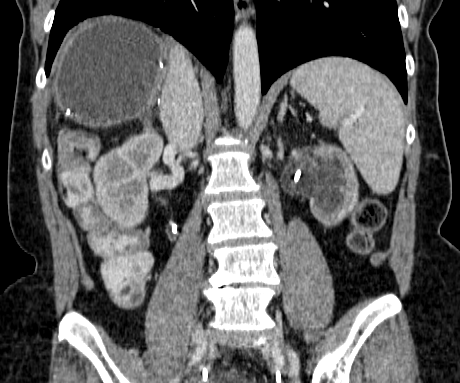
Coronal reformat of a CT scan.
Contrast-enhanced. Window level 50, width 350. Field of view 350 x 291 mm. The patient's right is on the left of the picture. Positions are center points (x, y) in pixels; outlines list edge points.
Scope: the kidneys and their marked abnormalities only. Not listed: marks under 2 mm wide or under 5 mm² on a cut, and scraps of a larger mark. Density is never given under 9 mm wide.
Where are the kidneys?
Right kidney tissue: outline (138, 134) (155, 134) (158, 136) (162, 143) (162, 152) (161, 156) (157, 160) (158, 160) (144, 175) (145, 179) (143, 180) (145, 182) (143, 184) (147, 188) (148, 199) (145, 204) (141, 222) (131, 229) (128, 229) (111, 221) (99, 203) (94, 188) (97, 186) (97, 185) (95, 182) (93, 170) (96, 167) (101, 156) (106, 154) (110, 150) (117, 148) (128, 140) (134, 138). Left kidney tissue: outline (320, 144) (332, 144) (342, 150) (350, 160) (355, 175) (359, 180) (358, 198) (351, 213) (339, 225) (336, 225) (334, 227) (325, 227) (321, 225) (318, 220) (314, 217) (311, 211) (310, 202) (315, 201) (323, 211) (334, 211) (341, 202) (341, 186) (344, 182) (341, 176) (343, 172) (339, 162) (337, 160) (324, 160) (321, 158) (316, 150) (317, 146).
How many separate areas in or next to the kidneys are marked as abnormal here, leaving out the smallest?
None.
No lesion is recorded in either kidney on this cut.